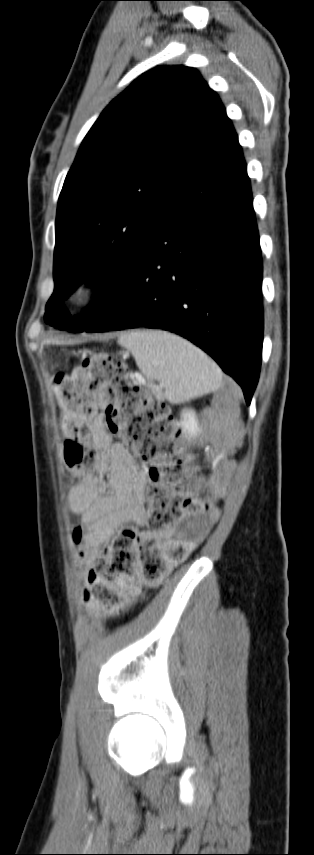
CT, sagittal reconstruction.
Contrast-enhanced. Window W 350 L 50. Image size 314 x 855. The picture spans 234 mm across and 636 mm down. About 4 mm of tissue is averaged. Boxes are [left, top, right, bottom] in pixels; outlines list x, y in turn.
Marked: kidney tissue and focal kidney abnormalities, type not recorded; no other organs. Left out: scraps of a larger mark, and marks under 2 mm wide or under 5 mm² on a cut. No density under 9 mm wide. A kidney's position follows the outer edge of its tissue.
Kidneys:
The left renal parenchyma is at [180, 409, 203, 435].
The left kidney has a focal abnormality of 87 mm, outline [224, 381, 231, 381, 234, 383, 241, 393, 239, 401, 239, 408, 241, 411, 241, 420, 245, 428, 245, 437, 243, 439, 243, 443, 235, 449, 236, 452, 232, 456, 235, 464, 234, 481, 231, 487, 227, 489, 227, 496, 219, 498, 213, 493, 197, 493, 181, 487, 189, 482, 209, 480, 214, 472, 214, 470, 210, 465, 211, 463, 206, 461, 205, 459, 206, 452, 211, 445, 207, 441, 197, 439, 200, 437, 197, 435, 202, 430, 199, 425, 199, 420, 204, 418, 202, 410, 205, 407, 210, 407, 212, 405, 215, 393, 223, 389]; mean about 65 HU, darker than the nearby kidney tissue (about 145 HU).